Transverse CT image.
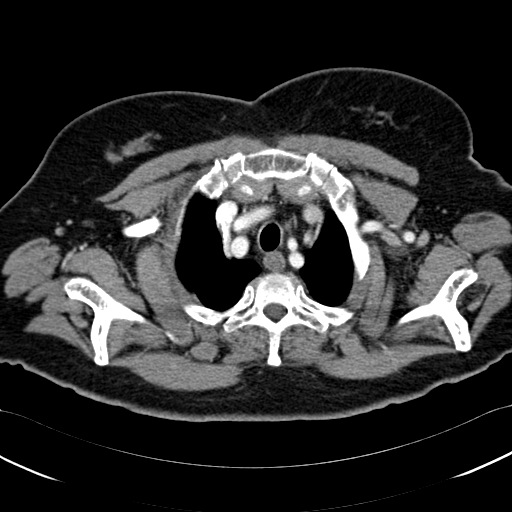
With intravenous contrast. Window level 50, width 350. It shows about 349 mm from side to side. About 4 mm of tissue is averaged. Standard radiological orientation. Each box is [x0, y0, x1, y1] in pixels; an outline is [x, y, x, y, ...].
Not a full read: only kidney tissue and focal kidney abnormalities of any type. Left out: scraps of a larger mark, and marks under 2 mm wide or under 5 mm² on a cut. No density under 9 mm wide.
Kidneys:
No kidney is on this slice, which lies about 20 cm above the level of the kidneys.